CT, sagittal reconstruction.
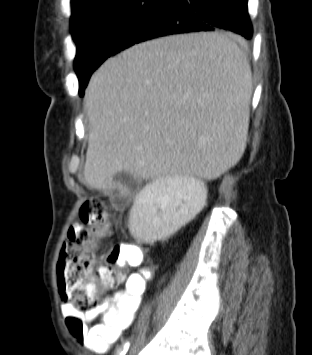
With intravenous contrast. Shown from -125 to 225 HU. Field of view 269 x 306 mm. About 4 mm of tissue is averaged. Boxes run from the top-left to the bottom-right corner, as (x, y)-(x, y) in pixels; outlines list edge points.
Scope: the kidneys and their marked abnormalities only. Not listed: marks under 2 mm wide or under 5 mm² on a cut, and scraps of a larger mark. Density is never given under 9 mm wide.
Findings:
The right renal parenchyma is at (125, 172)-(209, 245).
No abnormality is recorded in the right kidney on this cut.